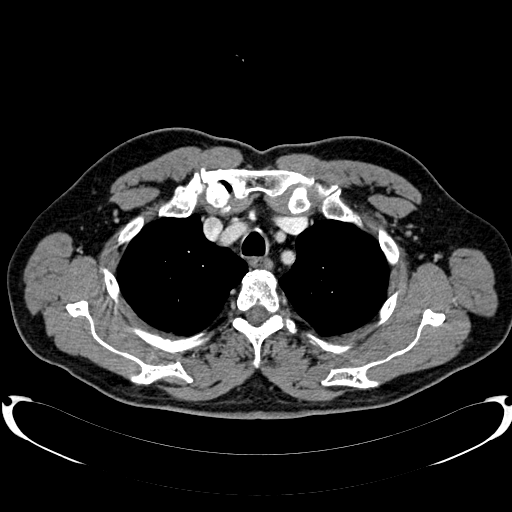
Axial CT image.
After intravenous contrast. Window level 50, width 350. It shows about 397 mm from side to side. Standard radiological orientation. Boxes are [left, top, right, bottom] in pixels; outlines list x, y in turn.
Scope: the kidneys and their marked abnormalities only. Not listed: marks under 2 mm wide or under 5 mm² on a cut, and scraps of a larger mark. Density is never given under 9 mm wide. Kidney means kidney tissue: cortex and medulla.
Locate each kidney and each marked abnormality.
This slice is about 24 cm above the level of the kidneys and shows no kidney.